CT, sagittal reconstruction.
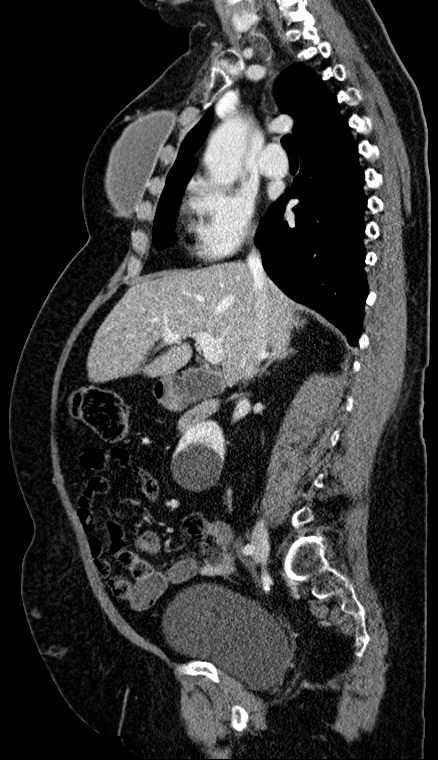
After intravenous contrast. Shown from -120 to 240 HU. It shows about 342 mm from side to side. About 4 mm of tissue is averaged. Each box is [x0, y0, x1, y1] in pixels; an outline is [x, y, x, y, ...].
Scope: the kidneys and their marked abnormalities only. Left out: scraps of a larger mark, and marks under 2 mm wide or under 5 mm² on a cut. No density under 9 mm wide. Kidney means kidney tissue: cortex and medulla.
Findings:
Right kidney tissue: outline [201, 422, 213, 423, 222, 431, 225, 438, 224, 463, 221, 464, 220, 457, 215, 452, 205, 446, 193, 446, 187, 448, 172, 459, 180, 439, 190, 429].
39 mm lesion of the right kidney, outline [196, 445, 207, 446, 217, 452, 221, 457, 221, 468, 218, 478, 212, 486, 202, 490, 193, 490, 184, 487, 180, 484, 174, 477, 172, 468, 172, 463, 175, 457, 180, 452, 185, 448]; about 5 HU inside, near water density.